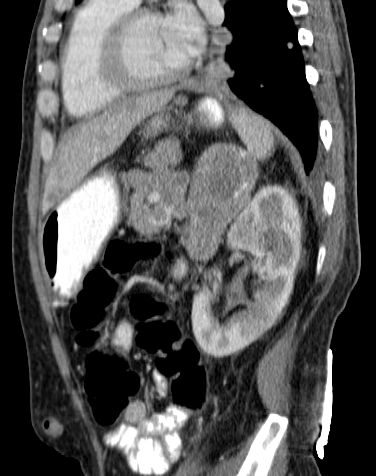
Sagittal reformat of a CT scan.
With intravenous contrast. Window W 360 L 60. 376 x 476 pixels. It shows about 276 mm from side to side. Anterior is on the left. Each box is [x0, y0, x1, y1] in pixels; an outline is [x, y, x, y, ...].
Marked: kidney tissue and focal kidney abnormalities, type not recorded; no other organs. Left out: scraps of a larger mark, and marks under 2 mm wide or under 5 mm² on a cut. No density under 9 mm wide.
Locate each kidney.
Left kidney tissue: [190, 184, 303, 359].
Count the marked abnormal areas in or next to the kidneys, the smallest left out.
None.
No abnormality is recorded in the left kidney on this cut.